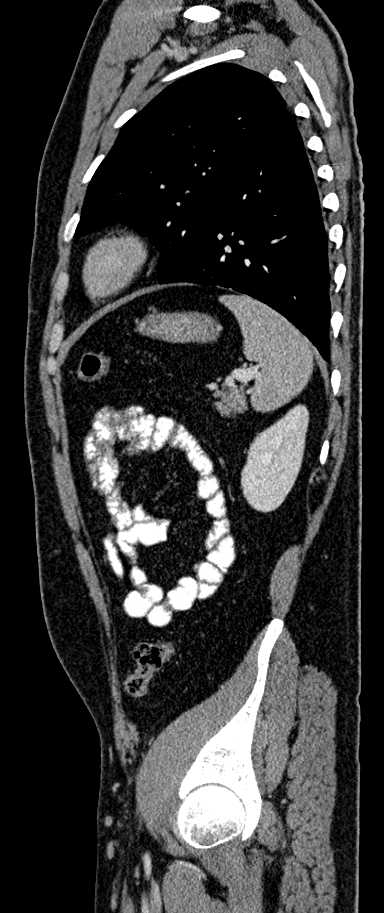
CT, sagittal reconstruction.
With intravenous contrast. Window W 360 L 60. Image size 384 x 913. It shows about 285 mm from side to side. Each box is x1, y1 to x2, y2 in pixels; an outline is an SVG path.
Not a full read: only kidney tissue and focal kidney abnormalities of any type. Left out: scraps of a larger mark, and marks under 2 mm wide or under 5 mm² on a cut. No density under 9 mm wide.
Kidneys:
Left kidney tissue: outline M297 407L305 408L309 415V422L307 425L305 437V447L299 472L292 489L287 494L283 502L275 510L271 512H258L253 509L247 501L241 487V475L247 462L248 451L252 443L262 432L271 427Z.
No focal abnormality is marked in the left kidney on this image.